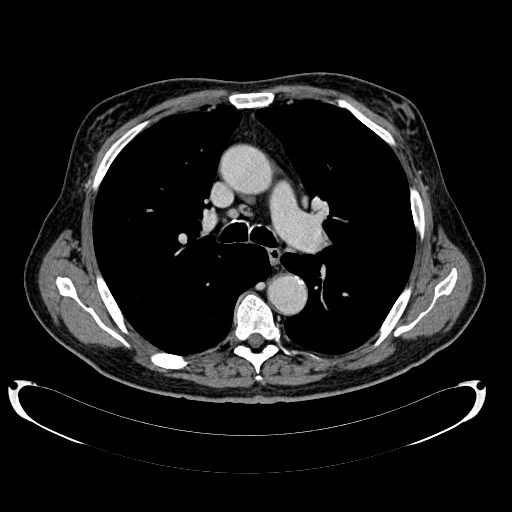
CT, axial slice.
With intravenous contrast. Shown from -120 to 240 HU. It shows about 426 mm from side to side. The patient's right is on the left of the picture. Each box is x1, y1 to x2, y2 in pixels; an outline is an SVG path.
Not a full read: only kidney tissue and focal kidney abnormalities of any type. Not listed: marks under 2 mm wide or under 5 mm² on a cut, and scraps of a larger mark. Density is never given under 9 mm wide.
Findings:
The slice lies above the level of the kidneys, by about 16 cm; no kidney tissue is cut.